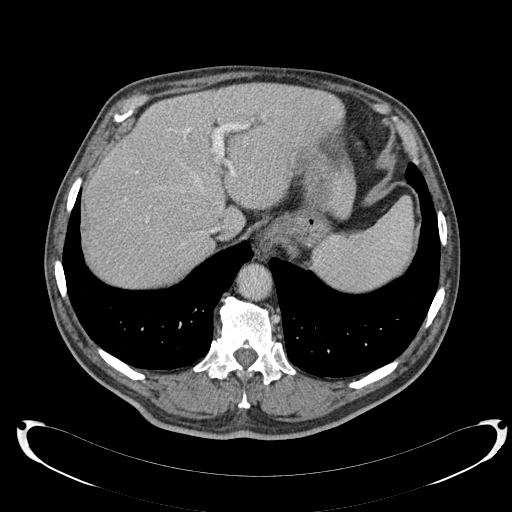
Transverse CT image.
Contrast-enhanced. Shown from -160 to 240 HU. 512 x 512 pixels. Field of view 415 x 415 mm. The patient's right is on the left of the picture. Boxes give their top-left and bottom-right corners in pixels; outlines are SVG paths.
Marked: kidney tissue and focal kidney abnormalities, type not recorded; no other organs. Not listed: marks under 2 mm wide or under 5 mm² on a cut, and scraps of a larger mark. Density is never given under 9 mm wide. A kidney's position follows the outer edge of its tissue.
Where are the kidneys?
This slice is about 6 cm above the level of the kidneys and shows no kidney.
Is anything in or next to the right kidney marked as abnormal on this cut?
No.
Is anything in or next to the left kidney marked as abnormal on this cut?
No.